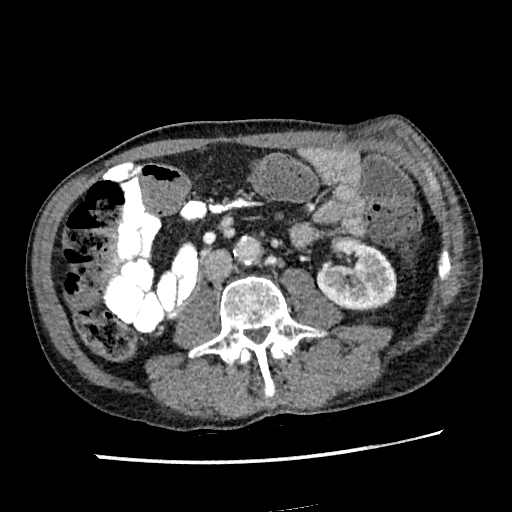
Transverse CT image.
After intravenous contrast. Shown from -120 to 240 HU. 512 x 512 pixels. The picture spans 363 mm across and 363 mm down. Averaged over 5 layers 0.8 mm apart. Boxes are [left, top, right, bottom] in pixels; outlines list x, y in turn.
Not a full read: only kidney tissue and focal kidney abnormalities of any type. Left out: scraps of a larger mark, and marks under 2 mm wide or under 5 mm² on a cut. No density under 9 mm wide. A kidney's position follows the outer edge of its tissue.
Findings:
No right kidney on this image. Left kidney tissue: [315, 236, 398, 312]; the slice crosses its middle third.
The left kidney shows no marked abnormality here.